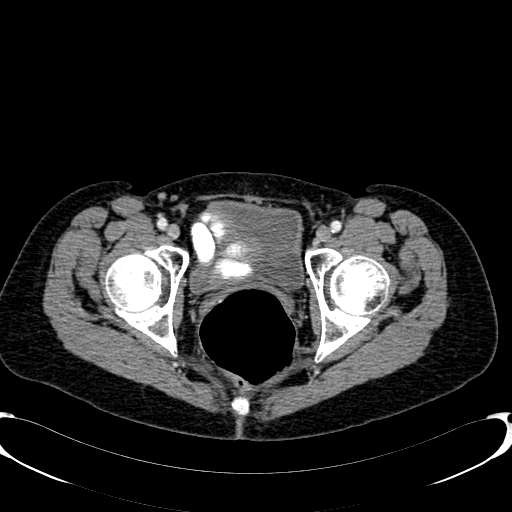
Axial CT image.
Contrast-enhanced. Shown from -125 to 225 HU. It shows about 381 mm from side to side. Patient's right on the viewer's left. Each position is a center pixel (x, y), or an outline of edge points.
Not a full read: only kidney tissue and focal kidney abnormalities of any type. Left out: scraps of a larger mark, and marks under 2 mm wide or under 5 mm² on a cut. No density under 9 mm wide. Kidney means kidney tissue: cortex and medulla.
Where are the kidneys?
No kidney is on this slice, which lies about 18 cm below the level of the kidneys.
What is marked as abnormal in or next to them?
None.